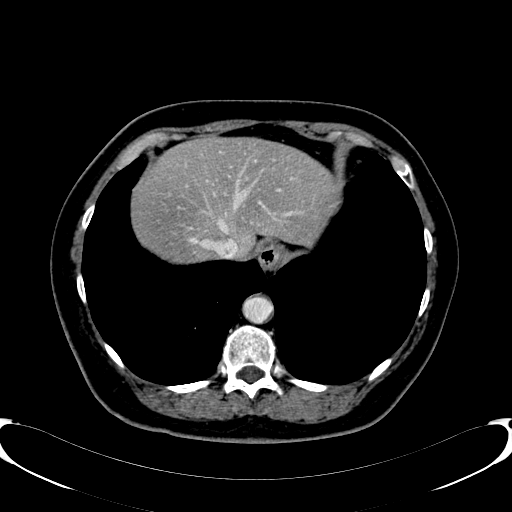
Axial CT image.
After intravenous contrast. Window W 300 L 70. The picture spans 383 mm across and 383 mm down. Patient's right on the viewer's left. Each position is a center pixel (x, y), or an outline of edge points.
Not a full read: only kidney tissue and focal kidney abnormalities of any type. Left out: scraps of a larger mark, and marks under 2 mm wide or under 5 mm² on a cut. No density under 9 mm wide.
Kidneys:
This slice is roughly 4 cm above the level of the kidneys and shows no kidney.